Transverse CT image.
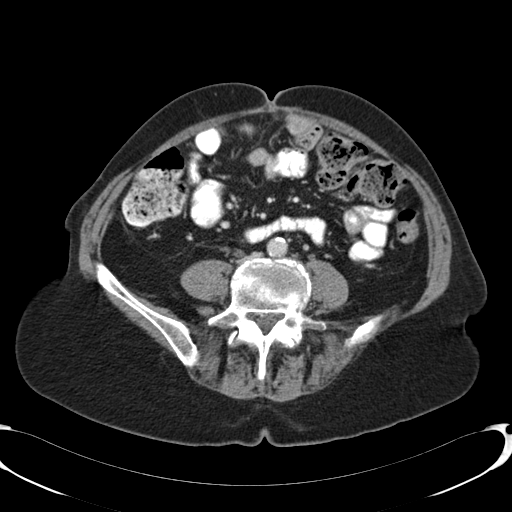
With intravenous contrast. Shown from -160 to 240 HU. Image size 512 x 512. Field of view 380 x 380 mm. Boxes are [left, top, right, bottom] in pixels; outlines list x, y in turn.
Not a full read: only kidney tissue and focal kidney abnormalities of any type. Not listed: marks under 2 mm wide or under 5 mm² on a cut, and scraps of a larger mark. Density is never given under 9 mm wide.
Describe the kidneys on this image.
No kidney is on this slice, which lies less than 3 cm below the level of the kidneys.